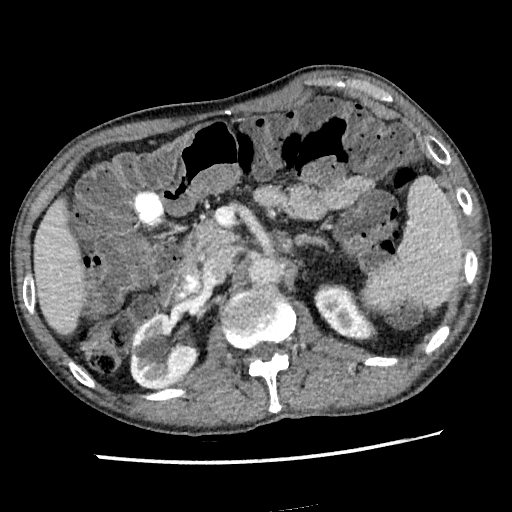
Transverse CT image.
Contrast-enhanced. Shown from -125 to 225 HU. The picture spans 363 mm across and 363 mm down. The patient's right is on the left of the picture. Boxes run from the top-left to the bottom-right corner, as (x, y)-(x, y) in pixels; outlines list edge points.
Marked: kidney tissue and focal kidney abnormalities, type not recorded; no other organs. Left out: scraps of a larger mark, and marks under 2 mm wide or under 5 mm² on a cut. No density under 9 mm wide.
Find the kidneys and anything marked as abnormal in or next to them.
Right kidney tissue: outline (157, 314) (168, 314) (166, 315) (170, 317) (173, 323) (173, 330) (171, 333) (167, 335) (159, 333) (158, 331) (154, 331) (152, 336) (147, 337) (141, 342) (140, 345) (137, 346) (135, 355) (139, 359) (139, 364) (143, 367) (154, 364) (151, 369) (152, 373) (157, 375) (160, 370) (166, 370) (168, 368) (167, 362) (170, 354) (172, 351) (176, 351) (181, 345) (196, 348) (198, 355) (192, 367) (183, 377) (168, 387) (162, 389) (152, 389) (142, 386) (132, 376) (132, 346) (135, 337) (141, 327) (148, 320) (157, 316). Left kidney tissue: outline (326, 285) (343, 286) (354, 296) (358, 308) (364, 313) (371, 324) (371, 337) (369, 337) (368, 339) (354, 339) (353, 337) (343, 336) (342, 334) (337, 333) (320, 315) (319, 310) (316, 306) (316, 293) (320, 288); the slice crosses its upper third.
- Focal abnormality of the right kidney, 32 by 27 mm, outline (153, 331) (159, 331) (158, 332) (159, 333) (166, 335) (171, 333) (171, 336) (168, 336) (166, 338) (166, 343) (171, 347) (177, 344) (178, 345) (176, 349) (172, 351) (169, 357) (167, 363) (168, 369) (161, 371) (161, 370) (158, 375) (152, 374) (151, 370) (152, 369) (151, 369) (155, 365) (154, 364) (142, 367) (139, 365) (139, 360) (135, 356) (137, 345) (139, 345) (141, 341) (146, 337) (151, 336); mean about 25 HU, darker than the nearby kidney tissue (about 165 HU).
No focal abnormality is marked in the left kidney on this image.